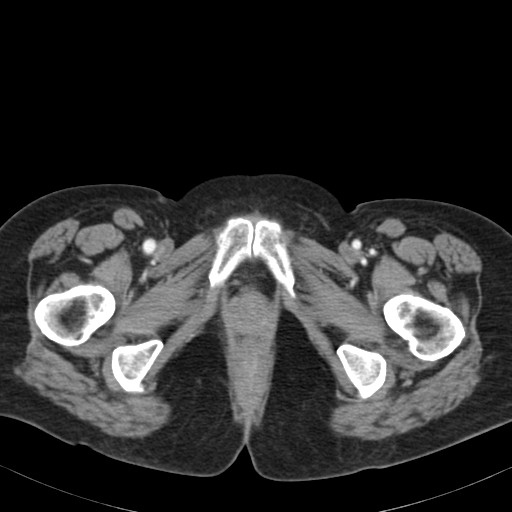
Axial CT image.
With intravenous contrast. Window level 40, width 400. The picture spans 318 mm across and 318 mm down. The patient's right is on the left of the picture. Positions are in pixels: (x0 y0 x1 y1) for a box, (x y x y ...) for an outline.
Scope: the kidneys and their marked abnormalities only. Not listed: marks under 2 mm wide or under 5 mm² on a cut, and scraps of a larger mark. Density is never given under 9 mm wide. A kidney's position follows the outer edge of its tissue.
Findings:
The slice lies below the level of the kidneys, by roughly 22 cm; no kidney tissue is cut.